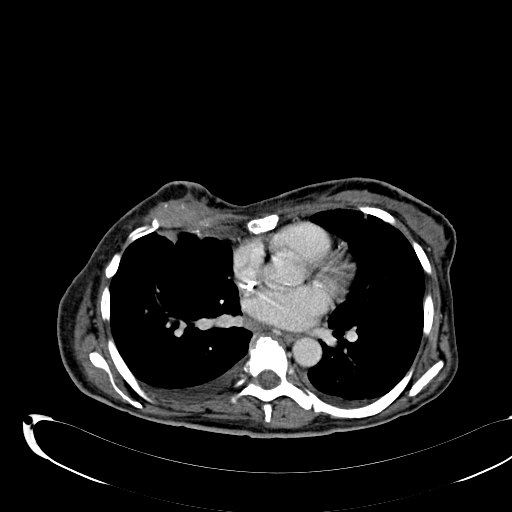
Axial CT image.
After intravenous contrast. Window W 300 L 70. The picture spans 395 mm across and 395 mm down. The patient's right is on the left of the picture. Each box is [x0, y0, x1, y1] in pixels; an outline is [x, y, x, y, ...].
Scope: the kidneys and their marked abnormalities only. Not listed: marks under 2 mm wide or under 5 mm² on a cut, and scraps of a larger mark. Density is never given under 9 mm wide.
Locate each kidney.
No kidney is on this slice, which lies roughly 9 cm above the level of the kidneys.
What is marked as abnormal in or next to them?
None.